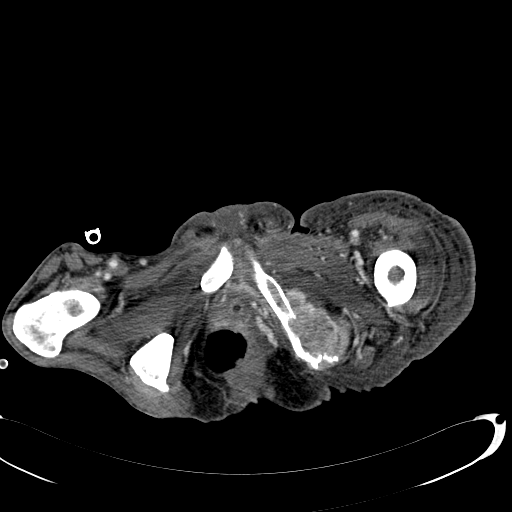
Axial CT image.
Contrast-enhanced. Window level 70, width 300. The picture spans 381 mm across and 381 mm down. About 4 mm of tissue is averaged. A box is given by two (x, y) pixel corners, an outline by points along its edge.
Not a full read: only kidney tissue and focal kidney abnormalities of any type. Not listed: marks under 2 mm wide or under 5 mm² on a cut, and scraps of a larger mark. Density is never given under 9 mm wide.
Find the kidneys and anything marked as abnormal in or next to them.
No kidney is on this slice, which lies roughly 17 cm below the level of the kidney.